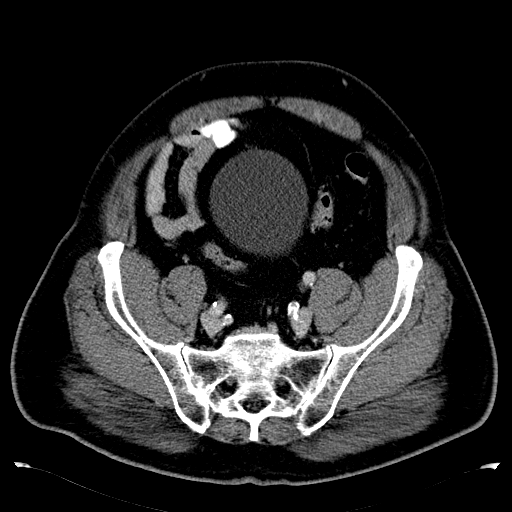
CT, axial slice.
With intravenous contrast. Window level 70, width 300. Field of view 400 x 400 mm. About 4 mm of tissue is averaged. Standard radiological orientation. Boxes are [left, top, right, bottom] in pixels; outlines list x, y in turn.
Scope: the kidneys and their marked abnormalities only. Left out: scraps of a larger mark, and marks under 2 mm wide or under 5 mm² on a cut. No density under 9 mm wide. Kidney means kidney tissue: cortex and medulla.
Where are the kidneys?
The slice lies below the level of the kidneys, by roughly 9 cm; no kidney tissue is cut.
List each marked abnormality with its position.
None.